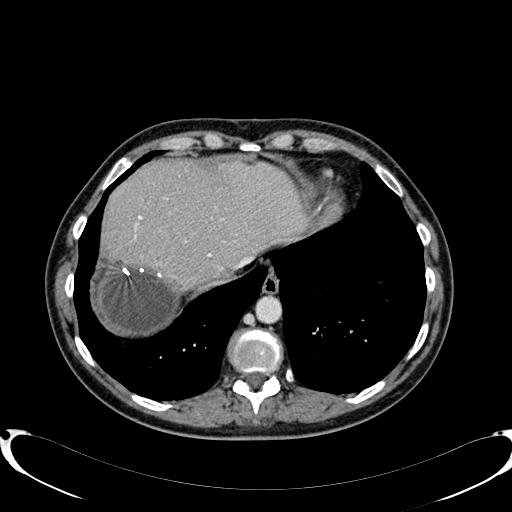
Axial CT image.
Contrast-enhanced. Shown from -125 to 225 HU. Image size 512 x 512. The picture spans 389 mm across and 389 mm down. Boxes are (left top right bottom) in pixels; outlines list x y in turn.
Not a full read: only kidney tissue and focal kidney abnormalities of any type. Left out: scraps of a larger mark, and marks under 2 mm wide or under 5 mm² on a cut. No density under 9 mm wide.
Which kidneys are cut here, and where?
The slice lies above the level of the kidneys, by roughly 4 cm; no kidney tissue is cut.
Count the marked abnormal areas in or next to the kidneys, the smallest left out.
None.